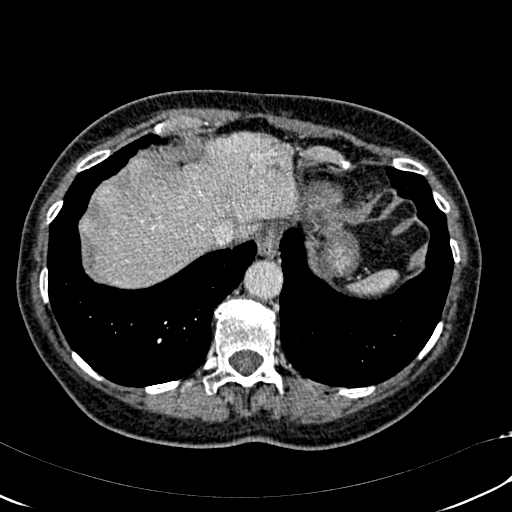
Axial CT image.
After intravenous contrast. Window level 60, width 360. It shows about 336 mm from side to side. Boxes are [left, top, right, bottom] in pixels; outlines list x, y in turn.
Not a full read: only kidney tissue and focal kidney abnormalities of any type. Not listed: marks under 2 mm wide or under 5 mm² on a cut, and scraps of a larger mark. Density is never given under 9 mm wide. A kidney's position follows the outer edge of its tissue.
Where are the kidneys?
The slice lies above the level of the kidneys, by roughly 4 cm; no kidney tissue is cut.
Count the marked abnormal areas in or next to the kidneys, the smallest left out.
None.